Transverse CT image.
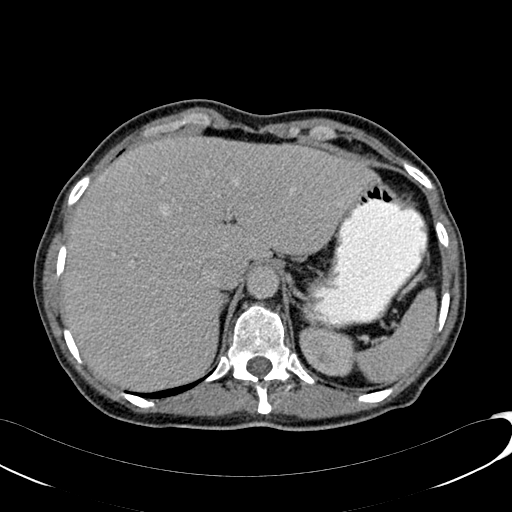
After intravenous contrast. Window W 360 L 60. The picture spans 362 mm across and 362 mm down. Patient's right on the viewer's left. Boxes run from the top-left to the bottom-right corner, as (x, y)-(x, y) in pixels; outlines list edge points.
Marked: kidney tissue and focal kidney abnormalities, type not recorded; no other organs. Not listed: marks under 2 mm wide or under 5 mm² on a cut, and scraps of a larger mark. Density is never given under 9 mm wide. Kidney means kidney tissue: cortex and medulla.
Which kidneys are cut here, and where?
No right kidney on this image. Left kidney tissue: (298, 326)-(356, 378), at the level of its upper pole.
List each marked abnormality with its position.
No lesion is recorded in the left kidney on this cut.